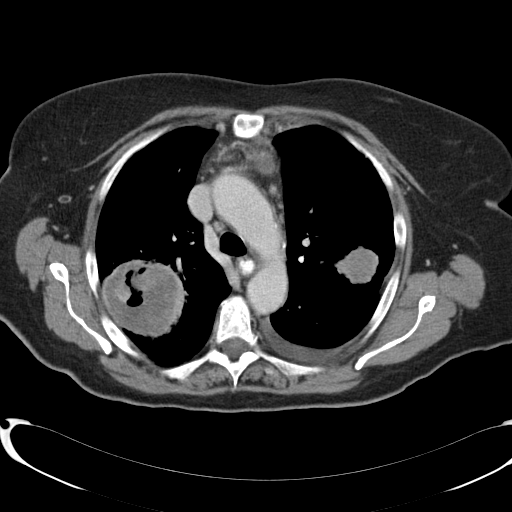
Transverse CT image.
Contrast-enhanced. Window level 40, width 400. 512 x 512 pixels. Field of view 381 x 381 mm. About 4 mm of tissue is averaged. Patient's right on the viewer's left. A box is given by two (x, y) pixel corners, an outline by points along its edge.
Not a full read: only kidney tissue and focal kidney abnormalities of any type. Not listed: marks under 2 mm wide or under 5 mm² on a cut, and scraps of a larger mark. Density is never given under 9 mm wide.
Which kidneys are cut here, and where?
No kidney is on this slice, which lies about 17 cm above the level of the kidneys.
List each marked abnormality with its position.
None.